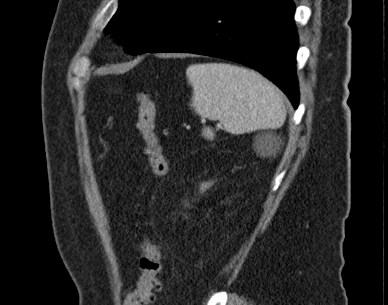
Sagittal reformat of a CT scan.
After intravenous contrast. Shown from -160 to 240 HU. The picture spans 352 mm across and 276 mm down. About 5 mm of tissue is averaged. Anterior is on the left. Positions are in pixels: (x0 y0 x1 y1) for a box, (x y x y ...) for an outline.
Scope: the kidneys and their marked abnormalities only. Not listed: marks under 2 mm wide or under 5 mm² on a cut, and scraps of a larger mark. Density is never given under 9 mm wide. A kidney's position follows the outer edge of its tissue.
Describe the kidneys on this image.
On the left, this cut meets only the abnormality; it joins the kidney tissue on other slices.
[{"finding": "abnormality", "kidney": "left", "size": "2.5 x 2.2 cm", "density": "mean about 0 HU, close to water in density", "location": "(254 131 283 157)"}]